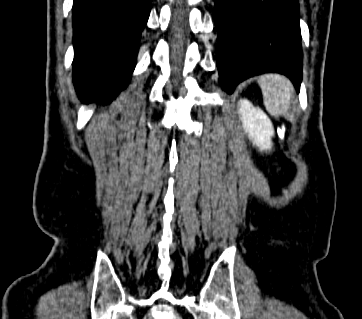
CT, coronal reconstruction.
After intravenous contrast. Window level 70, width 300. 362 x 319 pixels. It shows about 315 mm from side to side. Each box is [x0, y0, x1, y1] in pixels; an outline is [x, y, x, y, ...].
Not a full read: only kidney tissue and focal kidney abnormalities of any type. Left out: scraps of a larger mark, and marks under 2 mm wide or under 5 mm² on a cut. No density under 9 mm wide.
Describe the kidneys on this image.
No right kidney on this image. The left renal parenchyma is at [233, 98, 276, 155].
No focal abnormality is marked in the left kidney on this image.